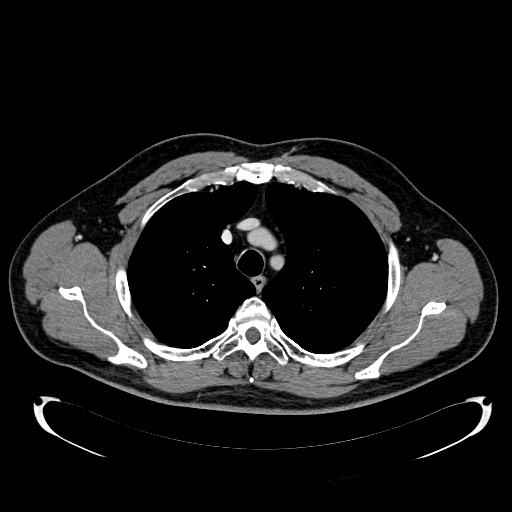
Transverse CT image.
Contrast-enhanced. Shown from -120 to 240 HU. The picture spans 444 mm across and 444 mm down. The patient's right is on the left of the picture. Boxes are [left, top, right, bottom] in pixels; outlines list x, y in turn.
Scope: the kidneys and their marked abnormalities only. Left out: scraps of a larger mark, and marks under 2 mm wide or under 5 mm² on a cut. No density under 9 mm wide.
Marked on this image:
No kidney is on this slice, which lies about 24 cm above the level of the kidneys.